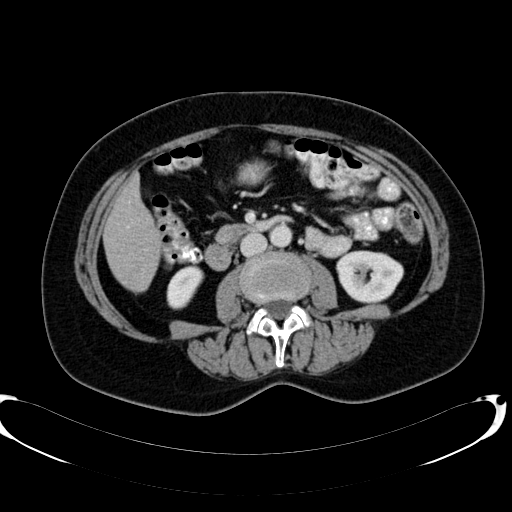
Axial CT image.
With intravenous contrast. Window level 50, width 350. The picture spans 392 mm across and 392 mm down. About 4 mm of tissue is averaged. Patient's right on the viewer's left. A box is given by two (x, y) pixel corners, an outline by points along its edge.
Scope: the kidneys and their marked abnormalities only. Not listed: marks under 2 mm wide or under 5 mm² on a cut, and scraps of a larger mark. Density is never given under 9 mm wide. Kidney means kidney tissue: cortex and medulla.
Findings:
Right kidney tissue: outline (188, 266) (196, 266) (201, 270) (202, 281) (199, 287) (197, 288) (195, 295) (192, 297) (191, 302) (187, 306) (180, 308) (178, 310) (177, 308) (171, 307) (170, 304) (168, 303) (167, 299) (168, 283) (179, 270) (187, 268), at the level of its lower pole. Left kidney tissue: outline (355, 251) (384, 253) (385, 255) (391, 257) (399, 264) (401, 264) (404, 268) (404, 276) (398, 283) (396, 289) (387, 299) (382, 300) (379, 303) (359, 302) (358, 300) (351, 298) (347, 294) (344, 287) (341, 285) (340, 278) (338, 277) (337, 272) (337, 263) (347, 253), cut through its lower pole.
No focal abnormality is marked in either kidney on this image.